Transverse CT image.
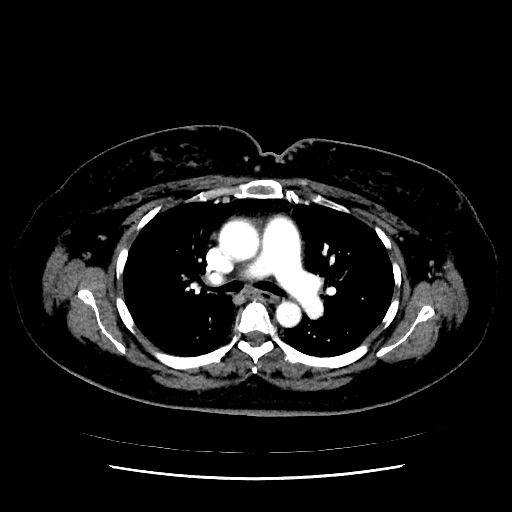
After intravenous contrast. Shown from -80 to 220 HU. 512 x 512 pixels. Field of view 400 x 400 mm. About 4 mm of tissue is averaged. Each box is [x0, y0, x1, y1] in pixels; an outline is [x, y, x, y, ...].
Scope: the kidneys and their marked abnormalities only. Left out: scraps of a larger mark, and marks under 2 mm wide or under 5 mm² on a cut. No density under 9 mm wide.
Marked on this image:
No kidney is on this slice, which lies about 14 cm above the level of the kidneys.